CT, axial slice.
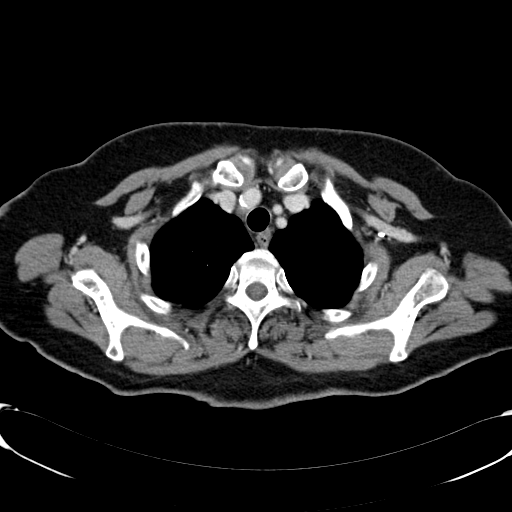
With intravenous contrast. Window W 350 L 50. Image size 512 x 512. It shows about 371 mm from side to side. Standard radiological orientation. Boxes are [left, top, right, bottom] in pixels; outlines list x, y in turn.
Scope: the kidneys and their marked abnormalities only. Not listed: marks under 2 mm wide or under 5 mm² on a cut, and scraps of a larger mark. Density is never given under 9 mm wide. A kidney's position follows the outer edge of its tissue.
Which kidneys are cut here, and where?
This slice is roughly 21 cm above the level of the kidneys and shows no kidney.
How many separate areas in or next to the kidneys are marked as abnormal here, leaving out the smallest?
None.